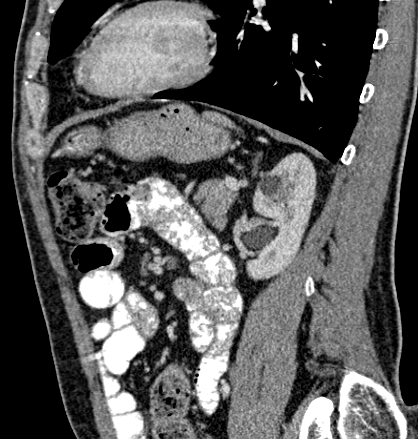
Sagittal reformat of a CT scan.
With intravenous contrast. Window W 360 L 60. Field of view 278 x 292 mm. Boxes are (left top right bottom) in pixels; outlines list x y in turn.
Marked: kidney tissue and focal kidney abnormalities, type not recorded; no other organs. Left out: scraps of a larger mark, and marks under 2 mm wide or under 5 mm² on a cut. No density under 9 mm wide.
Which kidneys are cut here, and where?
Left kidney tissue: outline (294 153 305 155 314 165 314 170 316 172 316 192 314 194 314 200 309 220 300 244 287 265 280 272 276 273 269 278 255 279 247 272 247 265 250 260 255 259 261 253 265 246 274 238 277 228 271 219 263 217 254 209 254 194 258 187 264 194 271 194 276 191 282 180 277 176 272 176 271 172 277 164 289 155).
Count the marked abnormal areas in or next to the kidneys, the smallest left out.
One.
- The left kidney has an abnormality of 16 x 12 mm, anterior upper third, outline (269 175 276 175 282 178 282 183 276 192 270 195 264 195 260 191 260 183 264 178); average density 10 HU, close to water in density, darker than the nearby kidney tissue (about 95 HU).